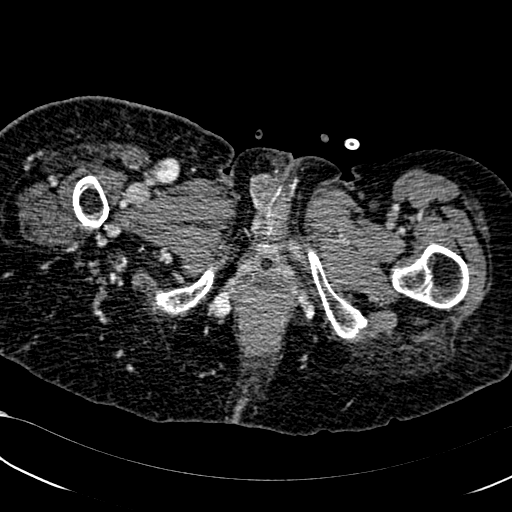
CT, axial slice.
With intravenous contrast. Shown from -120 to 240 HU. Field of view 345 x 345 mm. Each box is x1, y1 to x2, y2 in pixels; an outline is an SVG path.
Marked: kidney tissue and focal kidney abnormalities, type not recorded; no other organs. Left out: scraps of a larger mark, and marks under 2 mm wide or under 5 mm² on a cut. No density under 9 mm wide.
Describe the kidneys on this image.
No kidney is on this slice, which lies roughly 24 cm below the level of the kidney.